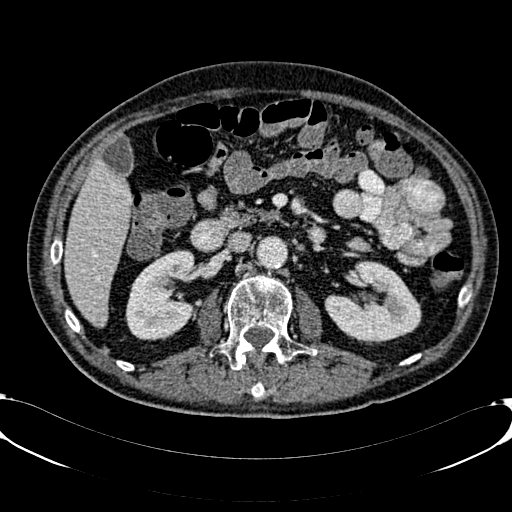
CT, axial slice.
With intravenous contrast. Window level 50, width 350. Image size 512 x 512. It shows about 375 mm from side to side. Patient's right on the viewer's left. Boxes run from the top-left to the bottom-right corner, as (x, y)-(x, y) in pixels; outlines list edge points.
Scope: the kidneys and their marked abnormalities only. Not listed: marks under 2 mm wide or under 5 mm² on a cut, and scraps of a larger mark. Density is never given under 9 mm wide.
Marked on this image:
Right kidney (124, 248)-(197, 342); the slice crosses its mid portion. Left kidney tissue: (323, 260)-(423, 344), cut through its mid portion.
The left kidney shows no marked focal lesion here.